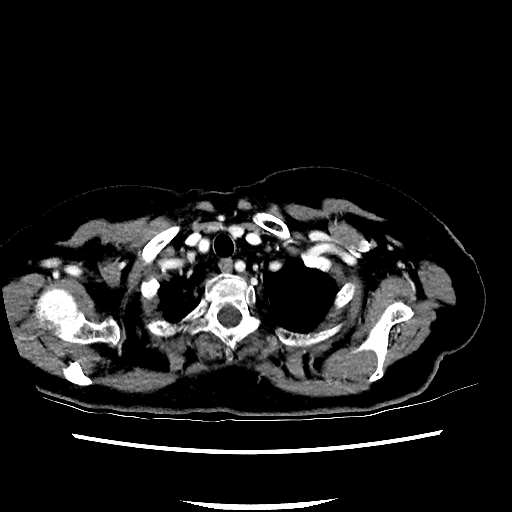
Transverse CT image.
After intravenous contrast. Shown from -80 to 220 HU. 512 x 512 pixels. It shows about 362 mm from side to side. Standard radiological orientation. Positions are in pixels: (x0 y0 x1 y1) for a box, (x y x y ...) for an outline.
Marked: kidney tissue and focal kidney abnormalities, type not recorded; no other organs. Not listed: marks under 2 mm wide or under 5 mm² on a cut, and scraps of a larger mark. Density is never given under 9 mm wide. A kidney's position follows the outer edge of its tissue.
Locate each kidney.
This slice is about 25 cm above the level of the kidneys and shows no kidney.
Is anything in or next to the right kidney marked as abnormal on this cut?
No.
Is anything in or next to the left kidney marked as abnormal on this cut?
No.